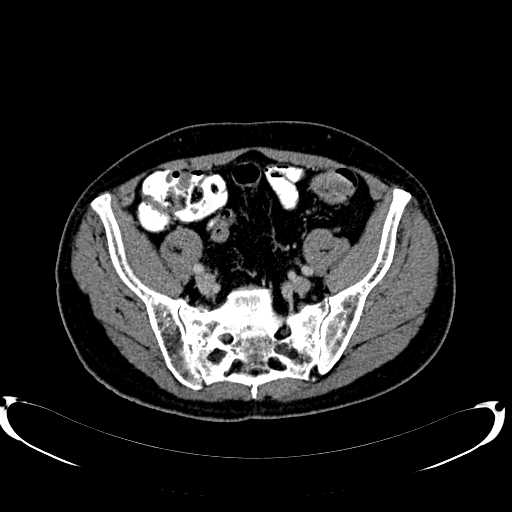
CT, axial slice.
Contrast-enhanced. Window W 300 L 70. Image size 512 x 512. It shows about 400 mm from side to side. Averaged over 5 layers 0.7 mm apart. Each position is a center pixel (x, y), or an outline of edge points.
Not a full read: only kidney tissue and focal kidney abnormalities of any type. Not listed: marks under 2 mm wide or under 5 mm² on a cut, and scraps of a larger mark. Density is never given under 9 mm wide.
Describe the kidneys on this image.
No kidney is on this slice, which lies about 9 cm below the level of the kidneys.